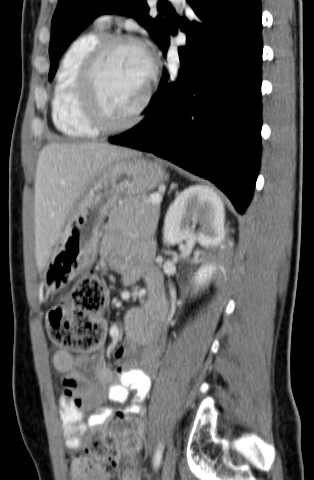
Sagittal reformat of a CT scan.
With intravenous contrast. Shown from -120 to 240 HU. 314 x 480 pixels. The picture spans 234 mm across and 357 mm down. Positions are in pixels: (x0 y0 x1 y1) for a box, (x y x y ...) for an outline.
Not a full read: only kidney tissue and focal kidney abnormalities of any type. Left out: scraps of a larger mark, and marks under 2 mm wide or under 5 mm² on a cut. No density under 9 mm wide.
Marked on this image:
Left kidney tissue: in two parts, outline (197 184 206 186 216 192 221 199 224 207 224 227 228 236 228 240 222 243 225 244 225 248 220 246 201 247 196 242 187 242 185 240 183 240 180 244 168 244 165 242 165 222 168 216 167 212 169 208 176 198 179 196 179 194 182 193 186 188) and outline (200 262 203 263 216 262 217 263 216 267 217 268 214 272 213 275 213 282 209 282 202 290 193 290 195 282 194 280 200 267 199 263).
[{"finding": "focal abnormality", "kidney": "left", "site": "posterior part", "size": "34 x 24 mm", "density": "average density 70 HU, hypodense to the adjacent parenchyma (145 HU)", "location": "outline (225 241 228 241 230 244 233 244 232 247 233 251 232 253 233 254 232 268 225 277 226 279 225 286 218 287 216 286 213 280 213 273 216 269 217 265 215 262 204 263 202 261 202 258 206 255 204 254 203 247 204 246 221 246 223 248 224 248 226 246 222 242)"}]